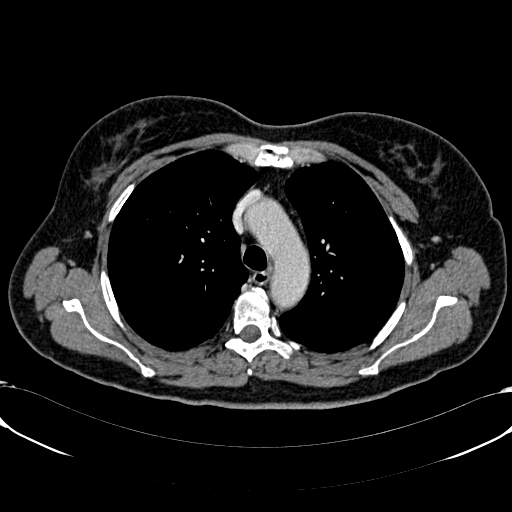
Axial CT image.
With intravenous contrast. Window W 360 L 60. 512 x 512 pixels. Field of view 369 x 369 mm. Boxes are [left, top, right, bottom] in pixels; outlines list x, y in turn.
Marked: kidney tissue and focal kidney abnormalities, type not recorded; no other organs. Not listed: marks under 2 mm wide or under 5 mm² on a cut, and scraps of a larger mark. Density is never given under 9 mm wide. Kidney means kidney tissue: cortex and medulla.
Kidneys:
This slice is roughly 18 cm above the level of the kidneys and shows no kidney.